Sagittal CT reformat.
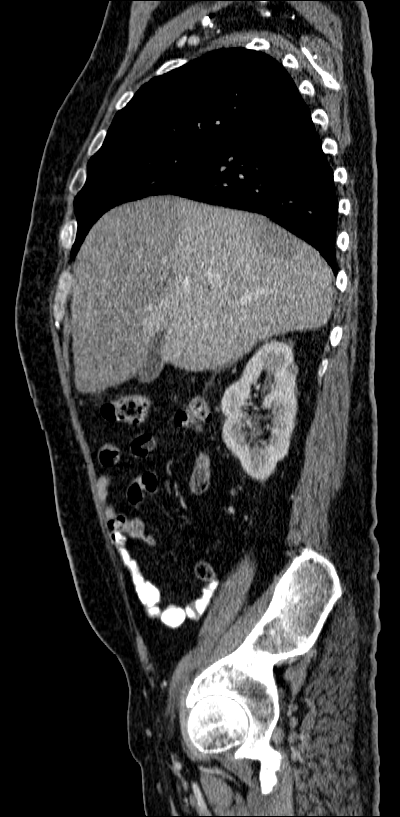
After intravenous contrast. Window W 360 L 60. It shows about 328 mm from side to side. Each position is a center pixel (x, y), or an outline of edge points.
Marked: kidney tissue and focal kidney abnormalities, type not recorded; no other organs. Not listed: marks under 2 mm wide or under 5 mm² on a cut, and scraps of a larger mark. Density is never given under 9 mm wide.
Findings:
Right kidney tissue: outline (274, 340) (284, 342) (286, 344) (293, 344) (293, 363) (289, 364) (287, 368) (290, 373) (296, 375) (297, 410) (295, 424) (293, 426) (290, 436) (289, 449) (284, 459) (278, 462) (274, 471) (269, 476) (268, 479) (262, 482) (251, 479) (246, 474) (242, 468) (239, 459) (230, 452) (224, 442) (223, 428) (226, 418) (221, 408) (221, 400) (230, 386) (238, 381) (243, 374) (243, 371) (248, 362) (254, 355) (265, 344) (268, 342) (272, 342).
[{"finding": "focal abnormality", "kidney": "right", "site": "posterior upper third", "size": "10 x 9 mm", "location": "center (292, 369)"}]